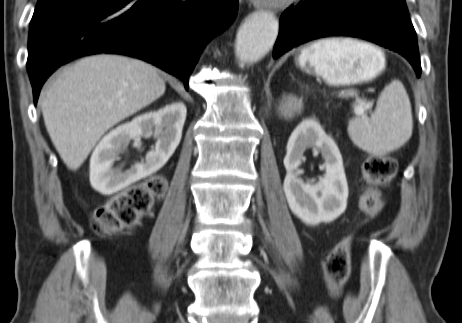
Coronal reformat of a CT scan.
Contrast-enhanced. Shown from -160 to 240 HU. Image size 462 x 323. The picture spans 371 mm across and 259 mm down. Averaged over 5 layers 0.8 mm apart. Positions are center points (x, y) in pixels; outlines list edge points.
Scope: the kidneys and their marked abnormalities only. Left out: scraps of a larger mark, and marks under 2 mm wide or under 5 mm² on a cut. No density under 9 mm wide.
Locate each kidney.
Right kidney tissue: outline (175, 103) (183, 104) (186, 107) (187, 113) (178, 146) (169, 160) (159, 170) (157, 170) (150, 176) (141, 179) (118, 192) (114, 192) (111, 194) (102, 194) (92, 187) (89, 178) (89, 163) (93, 151) (101, 140) (118, 126) (141, 115) (155, 111) (165, 105). Left kidney tissue: outline (306, 118) (316, 119) (323, 129) (336, 142) (341, 153) (343, 169) (349, 188) (347, 207) (345, 211) (337, 219) (333, 221) (321, 223) (314, 226) (310, 226) (299, 220) (292, 212) (286, 200) (283, 186) (286, 175) (286, 169) (283, 162) (289, 137) (297, 125).
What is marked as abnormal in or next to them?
No focal abnormality is marked in either kidney on this image.